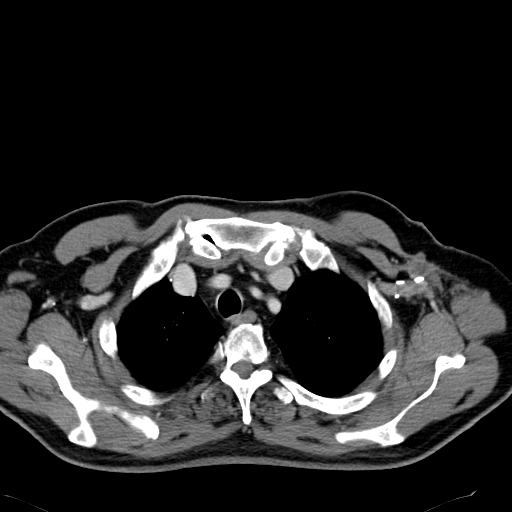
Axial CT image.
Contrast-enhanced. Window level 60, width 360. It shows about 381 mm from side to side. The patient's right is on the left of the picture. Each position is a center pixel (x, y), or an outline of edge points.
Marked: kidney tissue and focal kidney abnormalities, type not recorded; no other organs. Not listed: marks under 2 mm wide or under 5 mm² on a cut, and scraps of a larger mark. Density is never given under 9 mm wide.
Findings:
No kidney is on this slice, which lies about 22 cm above the level of the kidneys.